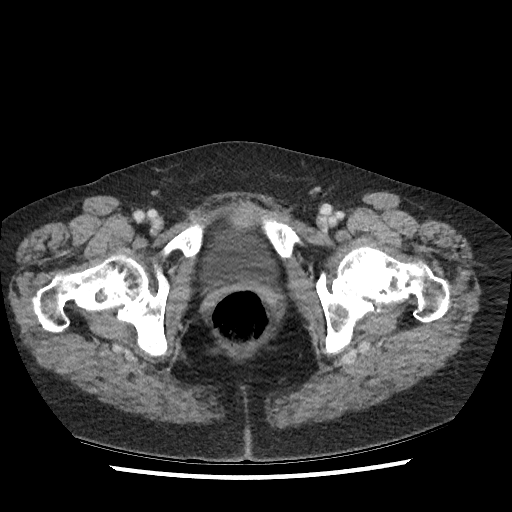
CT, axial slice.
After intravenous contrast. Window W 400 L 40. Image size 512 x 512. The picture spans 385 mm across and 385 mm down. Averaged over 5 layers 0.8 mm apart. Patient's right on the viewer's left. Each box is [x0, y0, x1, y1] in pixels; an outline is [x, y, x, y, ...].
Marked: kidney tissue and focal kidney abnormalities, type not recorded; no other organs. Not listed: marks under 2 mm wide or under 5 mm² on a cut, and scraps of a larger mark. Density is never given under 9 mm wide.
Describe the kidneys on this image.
The slice lies below the level of the kidneys, by about 20 cm; no kidney tissue is cut.